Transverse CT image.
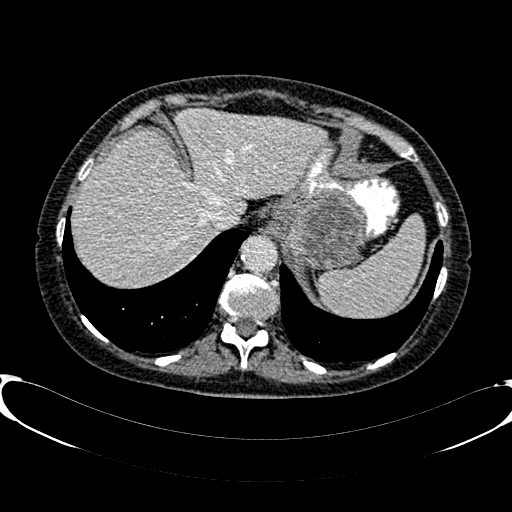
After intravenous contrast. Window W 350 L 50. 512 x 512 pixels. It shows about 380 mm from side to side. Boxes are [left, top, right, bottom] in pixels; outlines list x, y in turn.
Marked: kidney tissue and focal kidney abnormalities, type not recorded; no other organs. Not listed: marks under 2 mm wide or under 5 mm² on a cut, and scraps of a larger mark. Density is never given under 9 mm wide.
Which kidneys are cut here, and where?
No kidney is on this slice, which lies roughly 7 cm above the level of the kidney.
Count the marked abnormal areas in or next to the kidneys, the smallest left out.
None.